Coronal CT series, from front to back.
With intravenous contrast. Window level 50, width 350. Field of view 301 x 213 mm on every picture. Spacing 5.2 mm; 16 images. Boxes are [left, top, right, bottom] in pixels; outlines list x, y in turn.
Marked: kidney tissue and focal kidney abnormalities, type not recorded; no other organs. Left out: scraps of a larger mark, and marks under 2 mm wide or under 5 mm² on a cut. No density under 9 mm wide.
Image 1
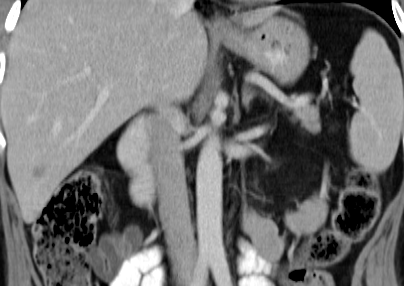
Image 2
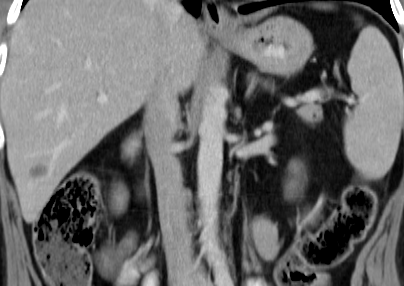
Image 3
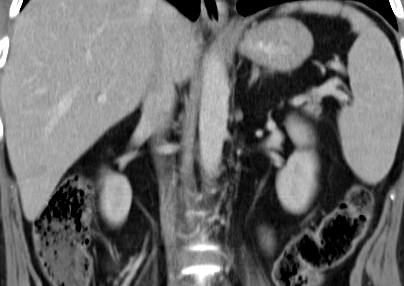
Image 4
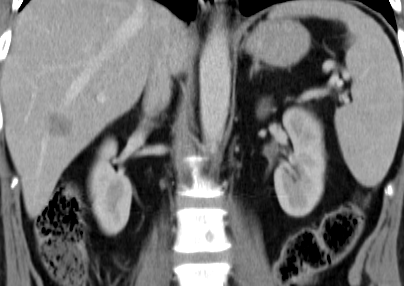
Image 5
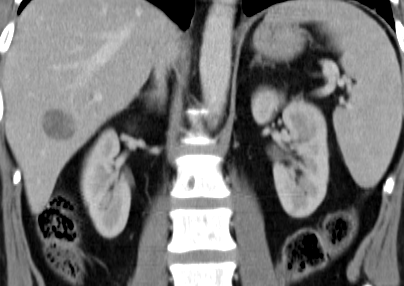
The left kidney comes into view on image 2. The right kidney comes into view on image 2. Images 1 to 5: no lesion recorded.
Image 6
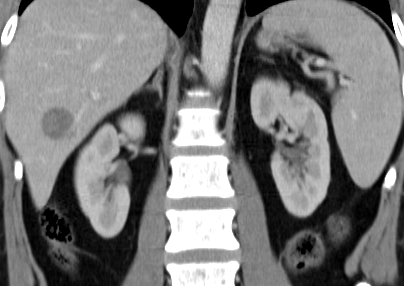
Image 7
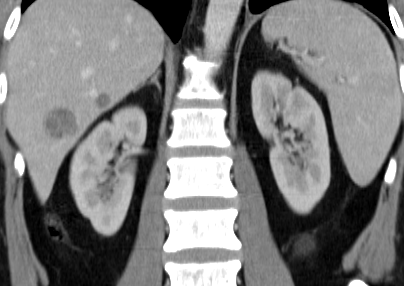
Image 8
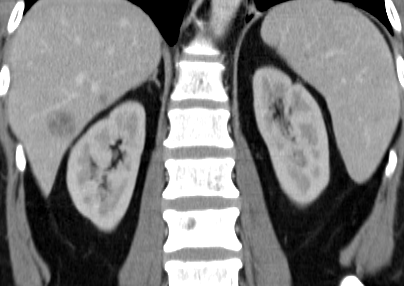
On image 6, right kidney [73, 114, 146, 240] and left kidney [248, 76, 333, 220]. Images 6 to 8: no lesion recorded.
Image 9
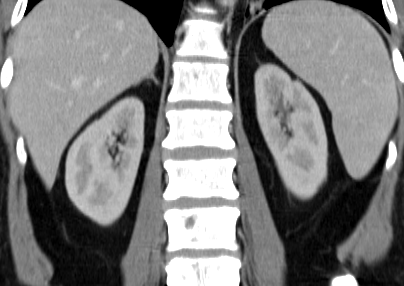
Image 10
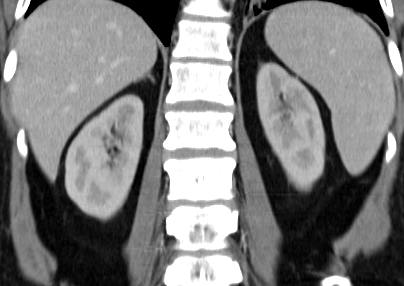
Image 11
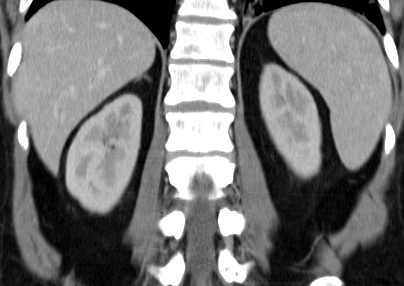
On image 10, right kidney [63, 91, 145, 222] and left kidney [255, 60, 327, 192]. No lesion is marked on images 9 to 11.
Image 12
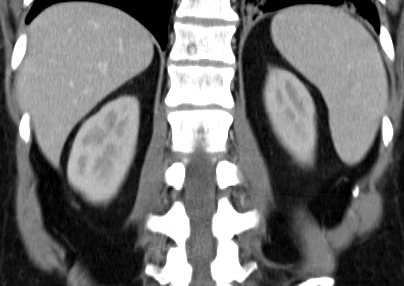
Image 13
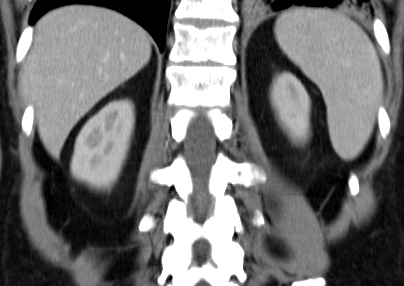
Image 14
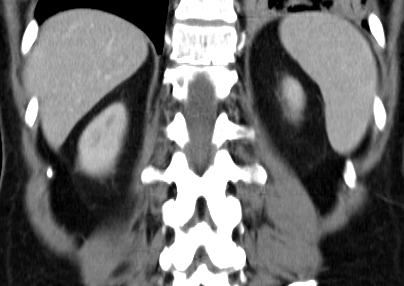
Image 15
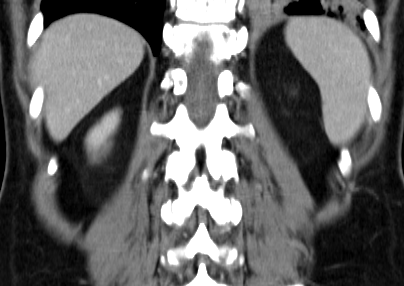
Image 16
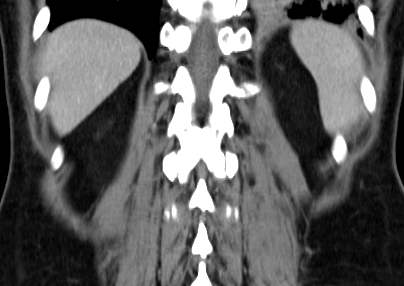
On image 15, right kidney [85, 109, 121, 156]. Images 12 to 16: no lesion recorded. The left kidney ends on image 14. Right kidney: last seen on image 15.
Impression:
The right kidney measures about 11.5 cm from pole to pole (tissue volume about 160 mL), with no marked lesions.
Left kidney: about 12.5 cm long, about 160 mL of kidney tissue, no marked lesions.